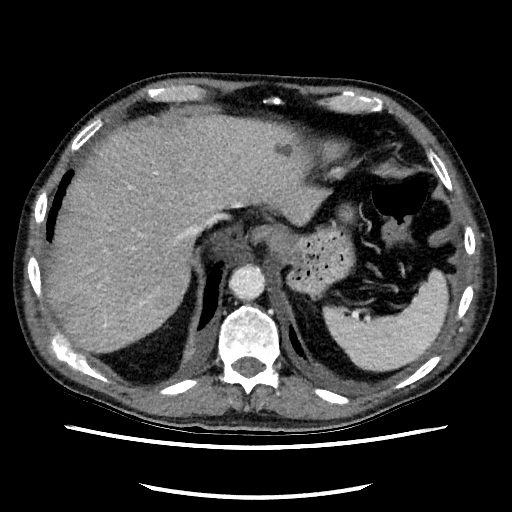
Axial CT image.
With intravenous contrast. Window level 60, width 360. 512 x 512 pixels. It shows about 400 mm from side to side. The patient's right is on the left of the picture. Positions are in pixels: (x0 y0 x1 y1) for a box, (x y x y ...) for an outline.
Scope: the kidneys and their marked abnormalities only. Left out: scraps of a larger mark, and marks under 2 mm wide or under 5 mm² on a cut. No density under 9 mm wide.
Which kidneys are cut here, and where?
This slice is less than 3 cm above the level of the kidneys and shows no kidney.
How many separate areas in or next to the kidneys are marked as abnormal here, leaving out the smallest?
None.